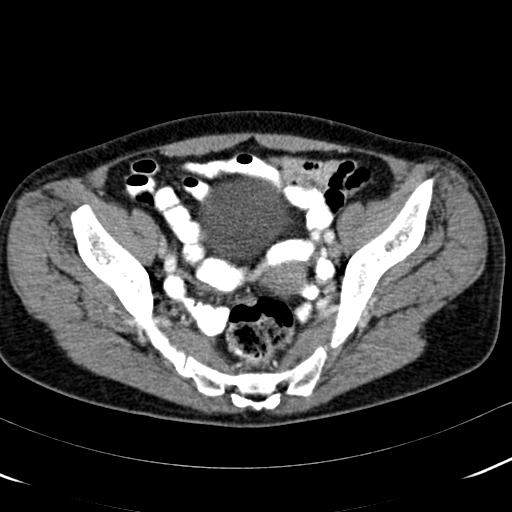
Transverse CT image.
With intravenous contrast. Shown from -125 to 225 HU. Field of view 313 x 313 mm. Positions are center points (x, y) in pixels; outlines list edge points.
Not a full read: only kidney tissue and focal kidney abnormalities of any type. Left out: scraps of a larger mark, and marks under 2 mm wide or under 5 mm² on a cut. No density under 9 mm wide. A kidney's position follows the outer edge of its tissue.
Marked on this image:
No kidney is on this slice, which lies roughly 12 cm below the level of the kidneys.